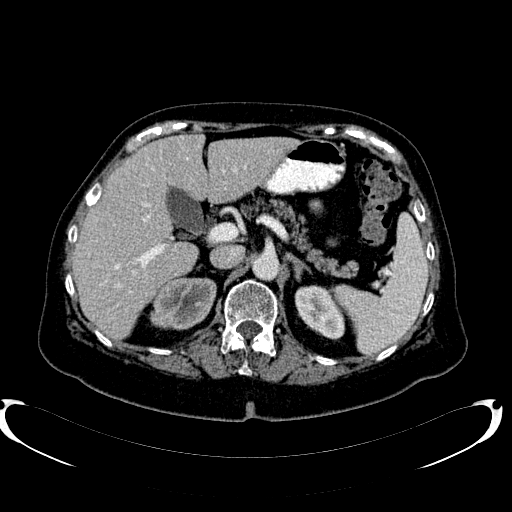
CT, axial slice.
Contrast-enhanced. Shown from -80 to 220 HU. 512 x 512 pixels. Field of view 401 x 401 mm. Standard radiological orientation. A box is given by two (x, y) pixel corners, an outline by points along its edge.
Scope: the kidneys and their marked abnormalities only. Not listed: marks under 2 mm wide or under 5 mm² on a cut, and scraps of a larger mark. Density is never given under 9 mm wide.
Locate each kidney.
Right kidney tissue: (149, 275)-(218, 332), at the level of its upper pole. The left renal parenchyma is at (293, 284)-(347, 342), cut through its upper pole.
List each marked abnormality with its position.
No focal lesion is recorded in either kidney on this cut.